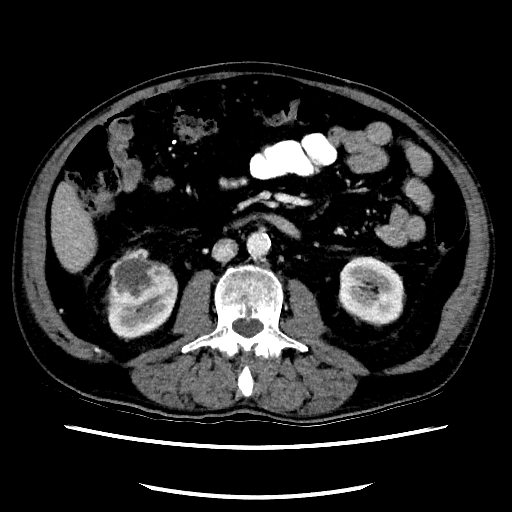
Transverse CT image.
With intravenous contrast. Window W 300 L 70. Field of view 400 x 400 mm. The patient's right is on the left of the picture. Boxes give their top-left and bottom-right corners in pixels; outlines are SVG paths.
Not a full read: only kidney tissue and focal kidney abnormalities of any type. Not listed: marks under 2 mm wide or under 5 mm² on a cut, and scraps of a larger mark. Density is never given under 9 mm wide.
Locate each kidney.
Right kidney tissue: outline M139 249L146 250L145 254L147 256L145 257V259L140 254L138 258H134L121 263L115 269V280L118 292L121 294L127 290L135 297H138L141 293V290L144 287L150 285L152 282V279L147 271L151 266V262L163 265L170 271L177 282L178 291L172 312L160 326L146 334L134 338H122L114 333L110 327L108 320L109 282L111 284L112 282L111 269L112 266L120 261L124 256H129L131 253L136 252Z, cut through its lower pole. The left renal parenchyma is at x1=337 y1=255 x2=405 y2=326; the slice crosses its lower pole.
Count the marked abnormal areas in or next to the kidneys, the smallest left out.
One.
The right kidney has an abnormality of 35 x 30 mm, anterior part, at x1=114 y1=253 x2=153 y2=298; attenuation near 25 HU, darker than the nearby kidney tissue (about 130 HU).
No focal abnormality is marked in the left kidney on this image.